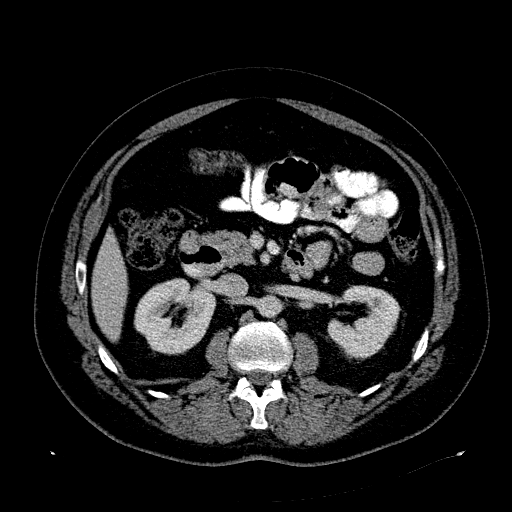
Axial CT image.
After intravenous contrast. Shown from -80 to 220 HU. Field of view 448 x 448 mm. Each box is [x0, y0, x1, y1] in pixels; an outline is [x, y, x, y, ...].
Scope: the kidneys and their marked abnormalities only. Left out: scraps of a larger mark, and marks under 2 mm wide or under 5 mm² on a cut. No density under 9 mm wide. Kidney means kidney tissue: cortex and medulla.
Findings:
Right kidney tissue: outline [171, 279, 182, 279, 185, 281, 188, 284, 189, 293, 195, 290, 201, 290, 212, 294, 216, 300, 214, 314, 204, 335, 196, 344, 182, 353, 164, 353, 154, 350, 146, 338, 136, 329, 134, 321, 136, 309, 141, 299, 155, 286, 163, 282, 169, 281]; the slice crosses its middle third. Left kidney tissue: outline [353, 286, 367, 286, 382, 289, 388, 294, 390, 294, 396, 300, 397, 304, 394, 306, 396, 307, 398, 305, 400, 308, 398, 322, 388, 339, 373, 354, 363, 358, 354, 356, 333, 342, 327, 332, 328, 322, 331, 319, 337, 319, 345, 327, 351, 329, 355, 329, 364, 323, 365, 316, 369, 307, 368, 305, 365, 303, 356, 302, 352, 300, 345, 302, 342, 297, 344, 290], at the level of its middle third.
| Finding and side | Description | Size on this cut | Attenuation | Position |
|---|---|---|---|---|
| focal lesion, left kidney | anterolateral part | 7 x 6 mm | - | [373, 297, 381, 306] |
No focal abnormality is marked in the right kidney on this image.